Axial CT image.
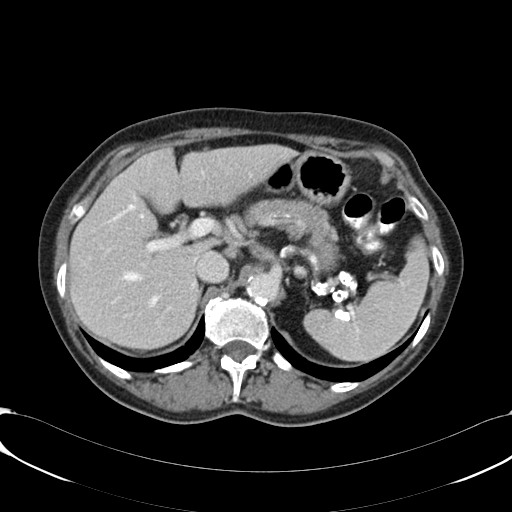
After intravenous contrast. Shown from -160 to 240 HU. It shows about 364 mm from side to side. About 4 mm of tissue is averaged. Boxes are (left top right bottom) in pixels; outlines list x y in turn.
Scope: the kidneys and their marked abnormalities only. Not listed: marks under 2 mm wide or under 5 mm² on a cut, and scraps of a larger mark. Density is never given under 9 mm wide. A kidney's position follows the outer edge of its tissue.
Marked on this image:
No kidney is on this slice, which lies less than 3 cm above the level of the kidneys.